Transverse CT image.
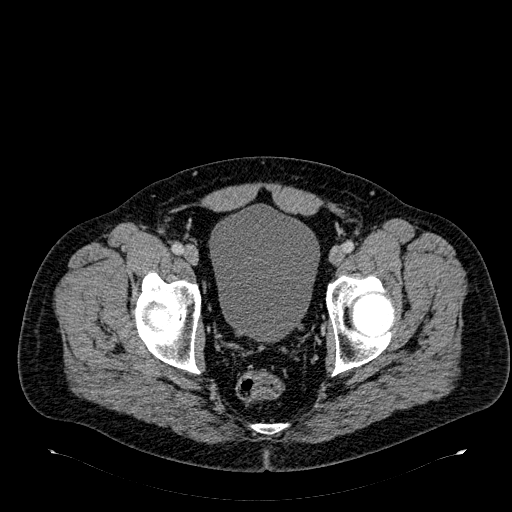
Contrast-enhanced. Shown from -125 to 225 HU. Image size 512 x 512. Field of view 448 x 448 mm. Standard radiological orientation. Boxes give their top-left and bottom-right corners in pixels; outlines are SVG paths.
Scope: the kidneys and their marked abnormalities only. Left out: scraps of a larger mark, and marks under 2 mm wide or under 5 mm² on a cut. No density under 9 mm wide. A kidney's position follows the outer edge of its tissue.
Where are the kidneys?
No kidney is on this slice, which lies roughly 19 cm below the level of the kidneys.
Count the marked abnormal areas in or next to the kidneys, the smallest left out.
None.